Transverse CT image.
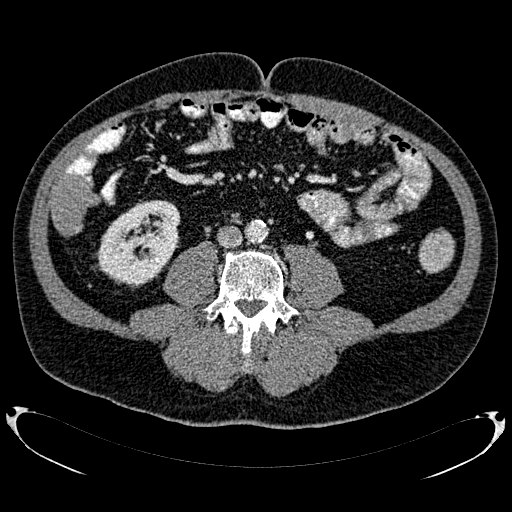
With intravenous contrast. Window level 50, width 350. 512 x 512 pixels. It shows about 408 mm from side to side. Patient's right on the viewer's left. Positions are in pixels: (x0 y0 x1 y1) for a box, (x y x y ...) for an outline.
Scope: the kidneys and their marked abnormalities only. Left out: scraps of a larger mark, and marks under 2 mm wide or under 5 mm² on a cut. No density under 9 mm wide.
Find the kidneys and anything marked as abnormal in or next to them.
Right kidney tissue: (97 199 182 288). No left kidney on this image.
No lesion is recorded in the right kidney on this cut.